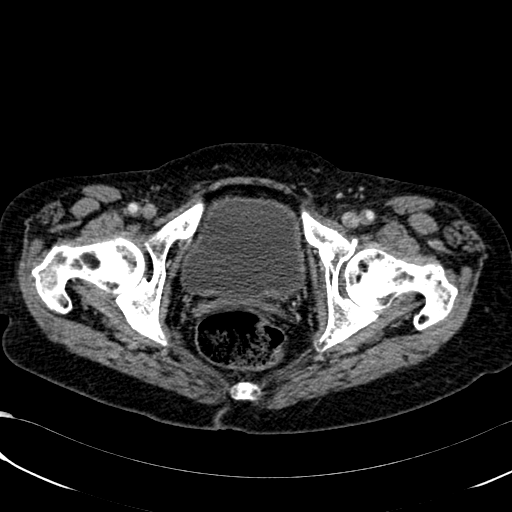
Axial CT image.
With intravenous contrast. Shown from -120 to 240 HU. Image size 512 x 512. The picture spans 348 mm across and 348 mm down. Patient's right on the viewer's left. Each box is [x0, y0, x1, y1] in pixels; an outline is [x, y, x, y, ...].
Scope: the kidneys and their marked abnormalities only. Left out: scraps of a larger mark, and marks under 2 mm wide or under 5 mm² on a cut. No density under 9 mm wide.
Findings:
The slice lies below the level of the kidneys, by about 16 cm; no kidney tissue is cut.